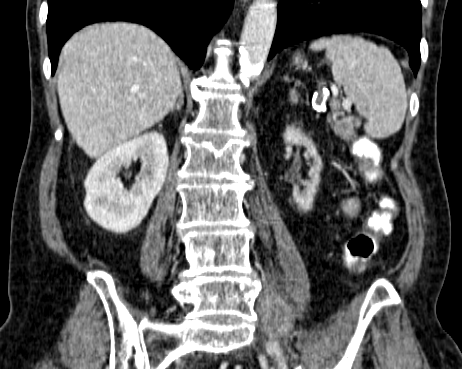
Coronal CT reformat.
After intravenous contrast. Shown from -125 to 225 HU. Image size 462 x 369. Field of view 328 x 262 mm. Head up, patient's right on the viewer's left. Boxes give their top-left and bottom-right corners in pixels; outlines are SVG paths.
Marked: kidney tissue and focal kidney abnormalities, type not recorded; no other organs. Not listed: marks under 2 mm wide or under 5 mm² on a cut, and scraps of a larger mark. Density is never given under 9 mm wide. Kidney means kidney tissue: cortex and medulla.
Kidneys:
Right kidney tissue: outline M148 133H159L161 135L167 146V151L169 154L168 167L161 188L156 196L152 199V204L144 219L131 232H117L115 230L105 228L85 210V182L88 172L101 158L105 156L113 148L126 141H130L136 137H141Z. Left kidney tissue: outline M287 127H295L303 133H305L306 138L316 146L321 156L320 183L315 193L311 208L307 211H303L294 204V188H301L303 186L304 180L309 177L308 172L311 167L309 163L312 160V158L304 146L298 143L287 141L284 138L283 131Z.
No focal abnormality is marked in either kidney on this image.